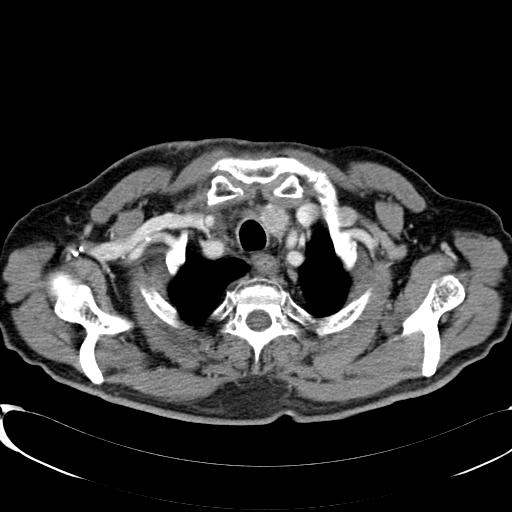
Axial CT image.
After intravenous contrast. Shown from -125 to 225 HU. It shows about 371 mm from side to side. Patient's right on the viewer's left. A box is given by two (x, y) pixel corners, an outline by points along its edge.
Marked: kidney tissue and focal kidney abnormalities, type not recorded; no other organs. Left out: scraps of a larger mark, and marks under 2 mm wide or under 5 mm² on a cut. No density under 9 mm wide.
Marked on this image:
This slice is about 23 cm above the level of the kidneys and shows no kidney.